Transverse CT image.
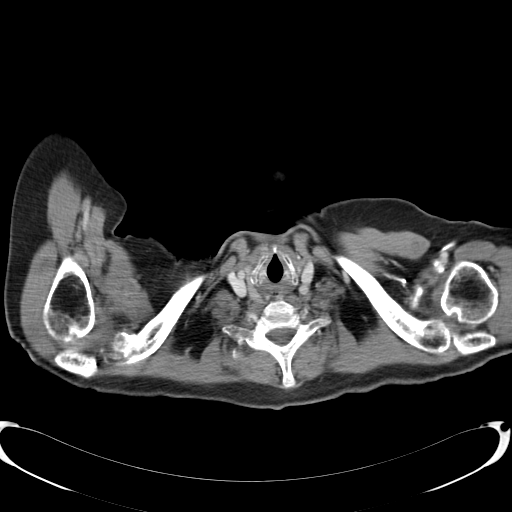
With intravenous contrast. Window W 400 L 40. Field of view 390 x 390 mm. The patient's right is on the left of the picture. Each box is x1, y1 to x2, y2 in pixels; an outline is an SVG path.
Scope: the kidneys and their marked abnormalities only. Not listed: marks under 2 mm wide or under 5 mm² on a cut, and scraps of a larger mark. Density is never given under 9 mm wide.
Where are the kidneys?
This slice is roughly 28 cm above the level of the kidney and shows no kidney.
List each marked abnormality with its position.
None.